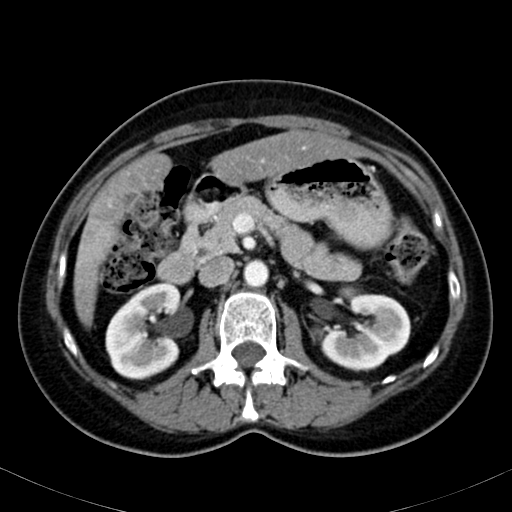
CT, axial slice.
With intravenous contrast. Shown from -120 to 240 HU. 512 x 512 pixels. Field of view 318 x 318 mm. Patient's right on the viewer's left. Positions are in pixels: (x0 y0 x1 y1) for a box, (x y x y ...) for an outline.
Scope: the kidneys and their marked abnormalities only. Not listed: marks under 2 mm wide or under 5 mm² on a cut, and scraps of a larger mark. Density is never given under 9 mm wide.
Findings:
Right kidney tissue: (104 282 182 380); the slice crosses its mid portion. The left renal parenchyma is at (321 293 412 371); the slice crosses its mid portion.
No focal abnormality is recorded in the right kidney on this cut.